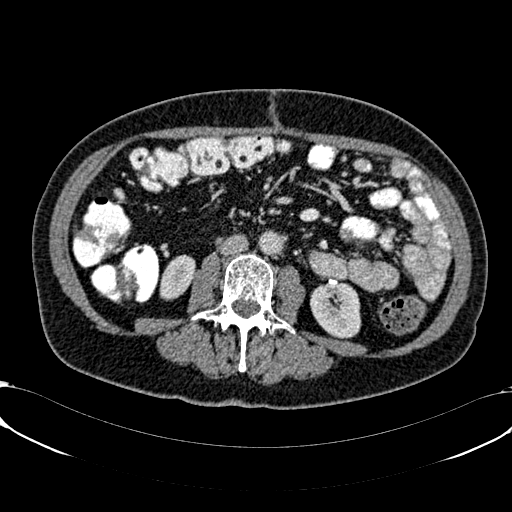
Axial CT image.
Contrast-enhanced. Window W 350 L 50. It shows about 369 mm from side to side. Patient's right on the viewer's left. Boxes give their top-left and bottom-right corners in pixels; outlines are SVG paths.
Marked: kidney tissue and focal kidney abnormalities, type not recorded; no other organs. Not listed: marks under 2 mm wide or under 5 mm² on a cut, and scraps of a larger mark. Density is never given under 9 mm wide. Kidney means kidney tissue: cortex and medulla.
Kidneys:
Right kidney tissue: outline M183 255L190 256L195 262V270L192 276L191 283L186 291L179 297L173 300H163L160 297V282L162 279V275L172 261L179 256Z; the slice crosses its lower pole. Left kidney tissue: outline M340 283L351 285L357 293L360 302V330L352 338H338L327 333L317 322L311 310V297L318 286Z, cut through its lower pole.
The right kidney shows no marked focal abnormality here.